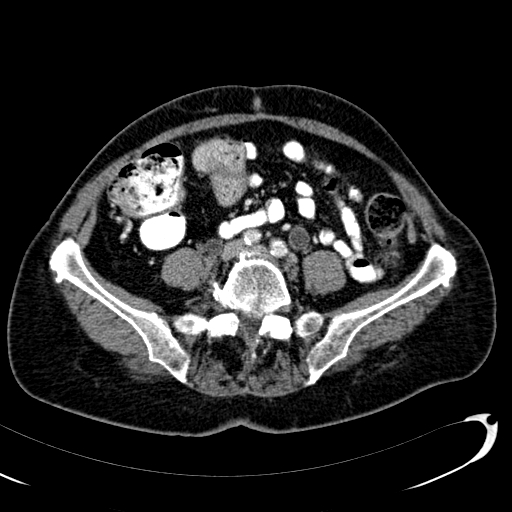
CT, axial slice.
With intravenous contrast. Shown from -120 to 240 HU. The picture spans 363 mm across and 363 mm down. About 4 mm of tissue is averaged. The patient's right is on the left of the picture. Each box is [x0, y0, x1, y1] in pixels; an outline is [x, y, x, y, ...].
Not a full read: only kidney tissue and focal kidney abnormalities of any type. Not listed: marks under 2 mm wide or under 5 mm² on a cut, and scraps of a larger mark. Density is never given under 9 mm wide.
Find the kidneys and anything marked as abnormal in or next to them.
This slice is less than 3 cm below the level of the kidneys and shows no kidney.